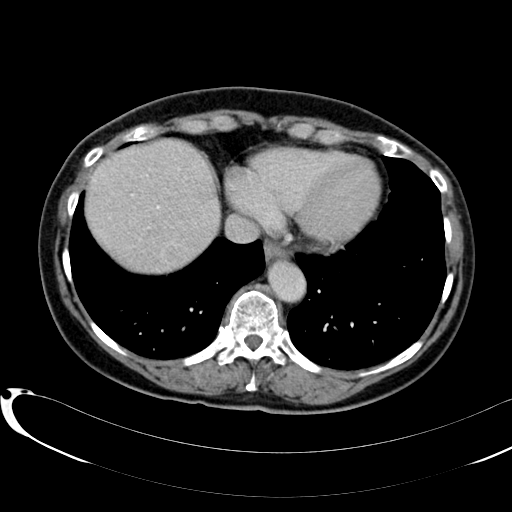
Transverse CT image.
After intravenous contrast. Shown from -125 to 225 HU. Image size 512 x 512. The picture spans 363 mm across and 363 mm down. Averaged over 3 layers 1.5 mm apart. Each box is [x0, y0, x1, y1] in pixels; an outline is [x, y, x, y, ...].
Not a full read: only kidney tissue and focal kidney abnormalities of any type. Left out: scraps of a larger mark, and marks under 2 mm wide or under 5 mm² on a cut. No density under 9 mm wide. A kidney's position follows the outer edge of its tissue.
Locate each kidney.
The slice lies above the level of the kidneys, by about 6 cm; no kidney tissue is cut.
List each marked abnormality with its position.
None.